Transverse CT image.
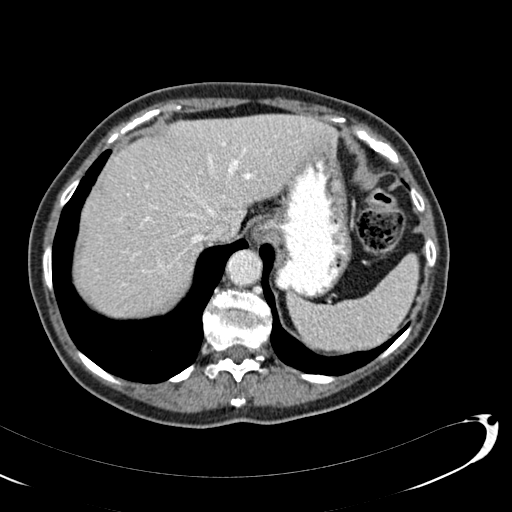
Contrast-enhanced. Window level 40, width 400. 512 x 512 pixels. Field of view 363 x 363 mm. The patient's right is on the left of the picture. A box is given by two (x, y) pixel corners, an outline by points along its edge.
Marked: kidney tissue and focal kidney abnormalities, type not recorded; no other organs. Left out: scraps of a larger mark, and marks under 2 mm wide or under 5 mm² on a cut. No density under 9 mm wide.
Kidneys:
This slice is about 3 cm above the level of the kidneys and shows no kidney.